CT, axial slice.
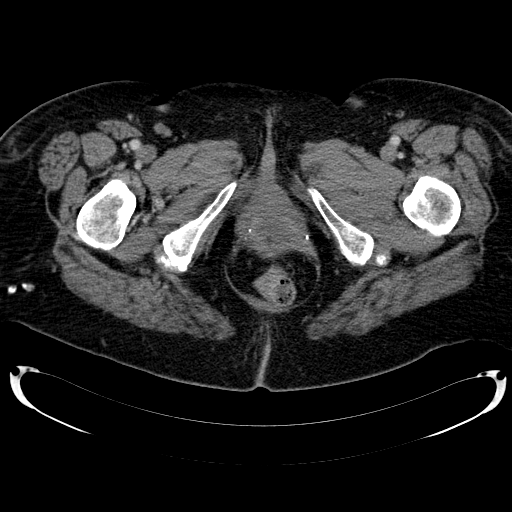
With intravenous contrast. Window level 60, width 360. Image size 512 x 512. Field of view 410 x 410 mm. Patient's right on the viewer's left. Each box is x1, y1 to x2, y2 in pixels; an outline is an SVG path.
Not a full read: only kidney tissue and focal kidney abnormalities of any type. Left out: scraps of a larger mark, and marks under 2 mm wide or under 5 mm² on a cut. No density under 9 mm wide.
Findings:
This slice is about 21 cm below the level of the kidney and shows no kidney.